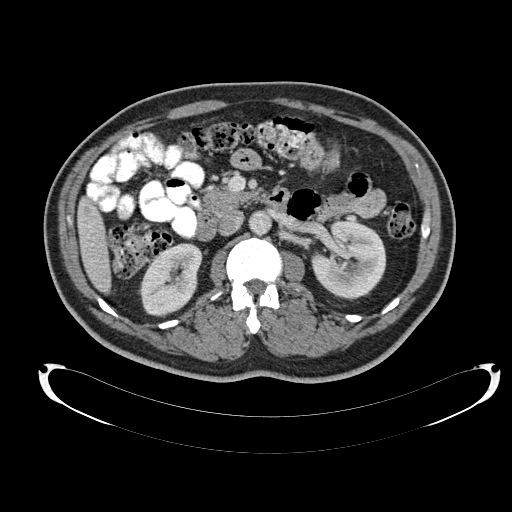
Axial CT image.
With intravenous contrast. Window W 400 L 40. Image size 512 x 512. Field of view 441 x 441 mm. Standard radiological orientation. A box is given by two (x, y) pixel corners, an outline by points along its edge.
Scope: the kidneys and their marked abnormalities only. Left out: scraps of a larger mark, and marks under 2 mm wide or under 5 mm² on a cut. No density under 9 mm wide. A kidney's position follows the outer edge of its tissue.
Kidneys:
Right kidney (140, 242)-(204, 317). Left kidney (310, 220)-(387, 300), at the level of its mid portion.
No focal abnormality is recorded in the right kidney on this cut.